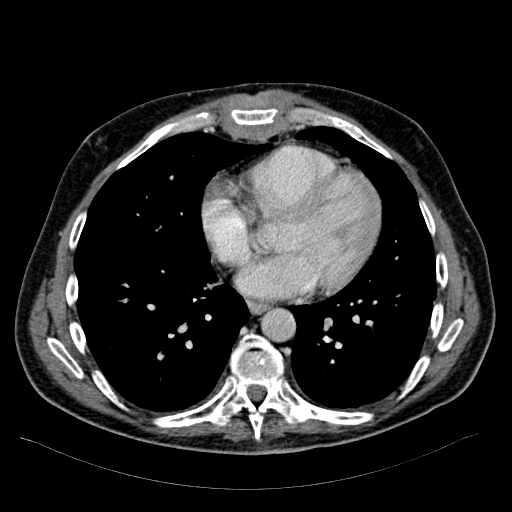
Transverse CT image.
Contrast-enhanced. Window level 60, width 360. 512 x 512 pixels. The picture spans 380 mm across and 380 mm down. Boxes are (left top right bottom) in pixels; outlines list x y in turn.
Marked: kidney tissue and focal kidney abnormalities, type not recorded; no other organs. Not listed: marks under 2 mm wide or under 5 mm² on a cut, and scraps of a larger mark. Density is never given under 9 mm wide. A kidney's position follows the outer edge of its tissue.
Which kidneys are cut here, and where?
This slice is about 10 cm above the level of the kidneys and shows no kidney.
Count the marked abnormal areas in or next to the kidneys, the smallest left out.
None.